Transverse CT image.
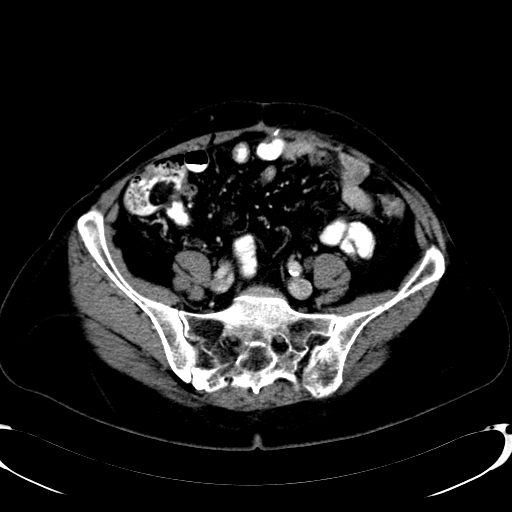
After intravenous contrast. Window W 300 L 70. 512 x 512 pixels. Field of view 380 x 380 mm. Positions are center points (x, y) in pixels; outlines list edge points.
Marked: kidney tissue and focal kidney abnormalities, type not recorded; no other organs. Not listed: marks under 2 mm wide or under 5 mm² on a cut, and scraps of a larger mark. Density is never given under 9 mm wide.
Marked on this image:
No kidney is on this slice, which lies roughly 6 cm below the level of the kidneys.